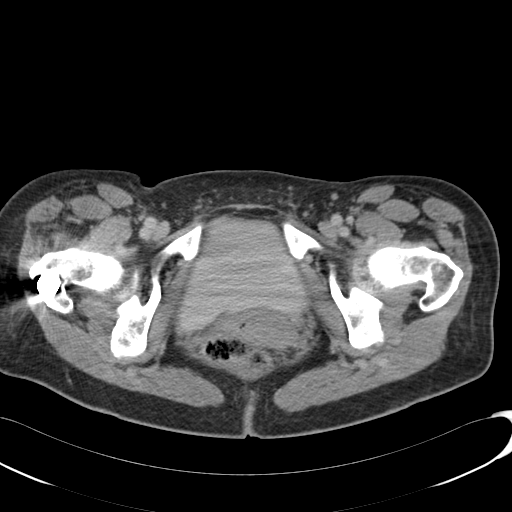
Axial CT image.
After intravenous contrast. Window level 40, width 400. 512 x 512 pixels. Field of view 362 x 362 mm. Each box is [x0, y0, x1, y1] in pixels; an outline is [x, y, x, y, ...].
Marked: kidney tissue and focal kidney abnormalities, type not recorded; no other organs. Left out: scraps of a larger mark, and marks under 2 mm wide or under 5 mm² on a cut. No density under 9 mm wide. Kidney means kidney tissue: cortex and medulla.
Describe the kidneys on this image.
The slice lies below the level of the kidneys, by roughly 21 cm; no kidney tissue is cut.